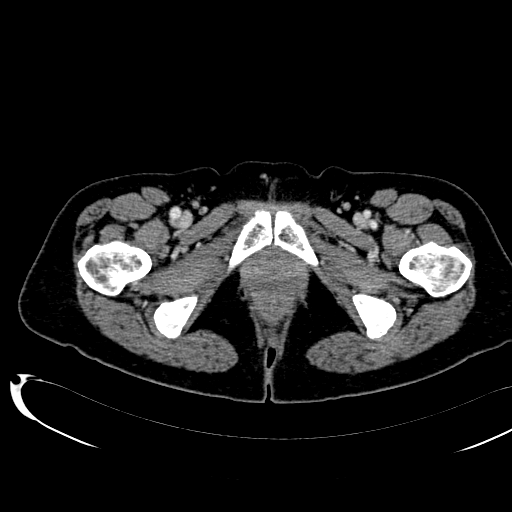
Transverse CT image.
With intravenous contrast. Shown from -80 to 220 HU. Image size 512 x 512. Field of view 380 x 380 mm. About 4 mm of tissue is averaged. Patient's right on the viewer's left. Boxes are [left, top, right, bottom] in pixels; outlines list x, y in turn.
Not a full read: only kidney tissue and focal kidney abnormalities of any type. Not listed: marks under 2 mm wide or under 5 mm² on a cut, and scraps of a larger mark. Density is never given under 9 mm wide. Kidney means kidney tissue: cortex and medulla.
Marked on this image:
This slice is roughly 20 cm below the level of the kidneys and shows no kidney.